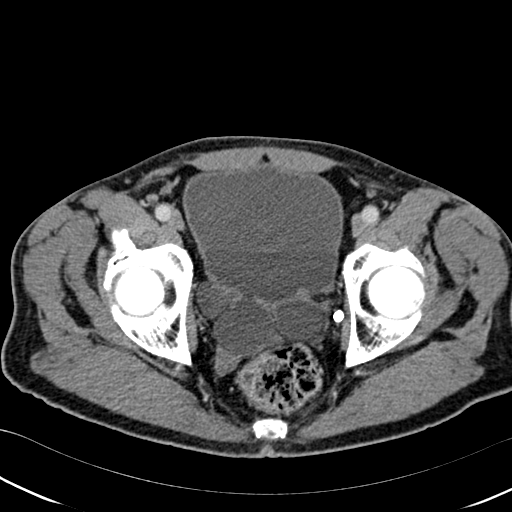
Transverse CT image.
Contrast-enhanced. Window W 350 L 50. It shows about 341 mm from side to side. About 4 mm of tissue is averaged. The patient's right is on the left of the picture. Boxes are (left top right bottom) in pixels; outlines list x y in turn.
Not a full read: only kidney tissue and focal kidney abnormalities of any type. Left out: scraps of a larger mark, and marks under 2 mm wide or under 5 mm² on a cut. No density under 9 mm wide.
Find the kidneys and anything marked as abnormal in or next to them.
The slice lies below the level of the kidneys, by about 16 cm; no kidney tissue is cut.